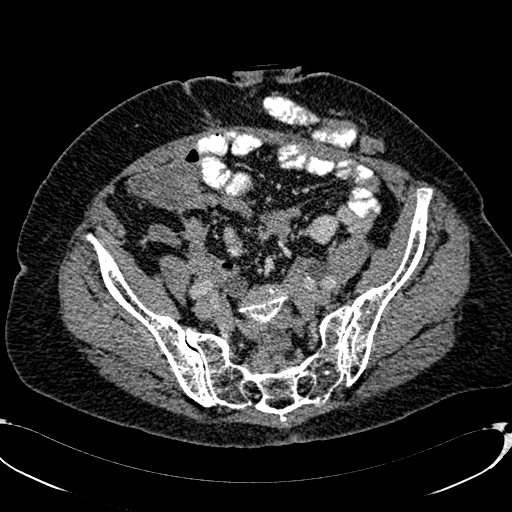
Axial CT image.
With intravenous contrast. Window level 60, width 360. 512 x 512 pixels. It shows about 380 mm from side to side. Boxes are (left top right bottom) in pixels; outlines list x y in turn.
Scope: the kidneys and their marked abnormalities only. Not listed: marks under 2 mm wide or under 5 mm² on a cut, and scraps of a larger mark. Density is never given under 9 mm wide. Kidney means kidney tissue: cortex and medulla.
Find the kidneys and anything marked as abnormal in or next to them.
The slice lies below the level of the kidneys, by about 5 cm; no kidney tissue is cut.